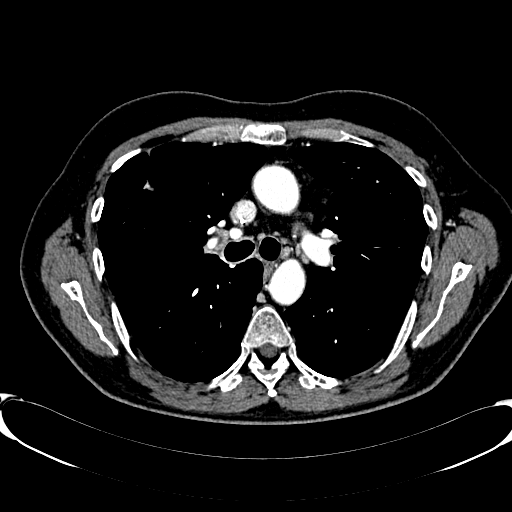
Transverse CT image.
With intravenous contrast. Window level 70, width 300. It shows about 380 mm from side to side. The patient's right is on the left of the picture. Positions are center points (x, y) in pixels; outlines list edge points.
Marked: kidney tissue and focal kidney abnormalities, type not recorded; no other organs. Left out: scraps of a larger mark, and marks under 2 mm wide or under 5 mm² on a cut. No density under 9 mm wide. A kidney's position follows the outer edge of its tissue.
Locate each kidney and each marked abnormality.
This slice is about 21 cm above the level of the kidneys and shows no kidney.